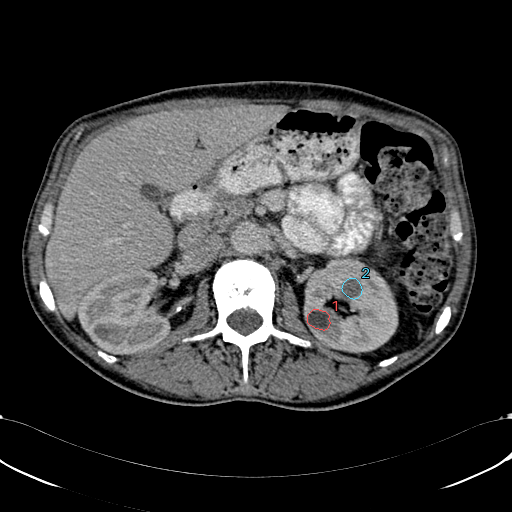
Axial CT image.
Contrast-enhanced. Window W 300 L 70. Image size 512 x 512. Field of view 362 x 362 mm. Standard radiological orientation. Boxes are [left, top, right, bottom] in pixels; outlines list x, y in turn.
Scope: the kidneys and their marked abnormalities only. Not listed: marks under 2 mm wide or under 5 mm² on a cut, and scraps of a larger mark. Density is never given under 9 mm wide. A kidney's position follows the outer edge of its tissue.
The right renal parenchyma is at [77, 268, 172, 357], cut through its mid portion. Left kidney tissue: [302, 258, 400, 355].
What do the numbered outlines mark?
1. Focal lesion of the left kidney, medial part, 15 x 12 mm, attenuation near 10 HU, near water density, hypodense to the adjacent parenchyma (80 HU).
2. The left kidney has a focal lesion of 13 x 12 mm, anterior part, average density 40 HU, hypodense to the adjacent parenchyma (100 HU).